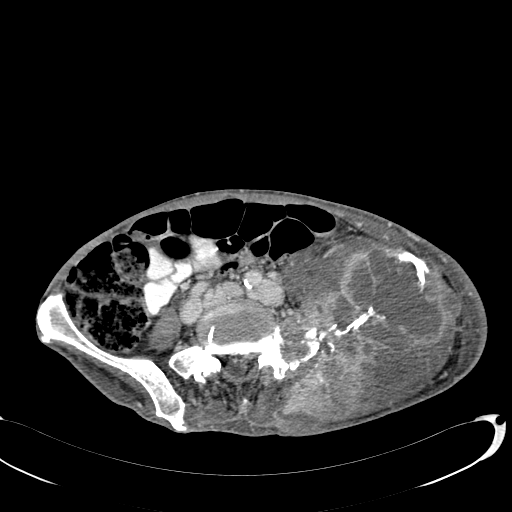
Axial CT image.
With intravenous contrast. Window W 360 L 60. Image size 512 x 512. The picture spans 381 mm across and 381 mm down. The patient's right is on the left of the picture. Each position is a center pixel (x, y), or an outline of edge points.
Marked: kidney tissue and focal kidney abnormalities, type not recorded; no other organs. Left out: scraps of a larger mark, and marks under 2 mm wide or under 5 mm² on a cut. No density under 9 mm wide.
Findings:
The slice lies below the level of the kidney, by less than 3 cm; no kidney tissue is cut.